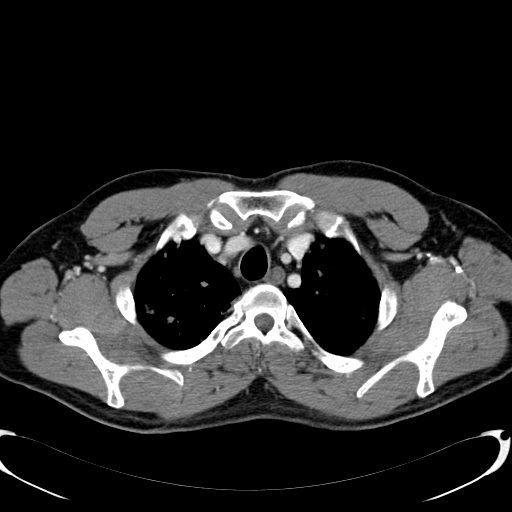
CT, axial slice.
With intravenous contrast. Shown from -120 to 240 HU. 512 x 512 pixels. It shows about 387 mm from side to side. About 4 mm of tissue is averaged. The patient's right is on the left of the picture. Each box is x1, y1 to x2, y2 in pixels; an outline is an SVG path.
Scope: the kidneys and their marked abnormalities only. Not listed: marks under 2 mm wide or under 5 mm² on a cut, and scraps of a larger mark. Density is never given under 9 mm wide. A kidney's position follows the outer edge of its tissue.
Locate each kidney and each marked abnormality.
This slice is roughly 21 cm above the level of the kidney and shows no kidney.